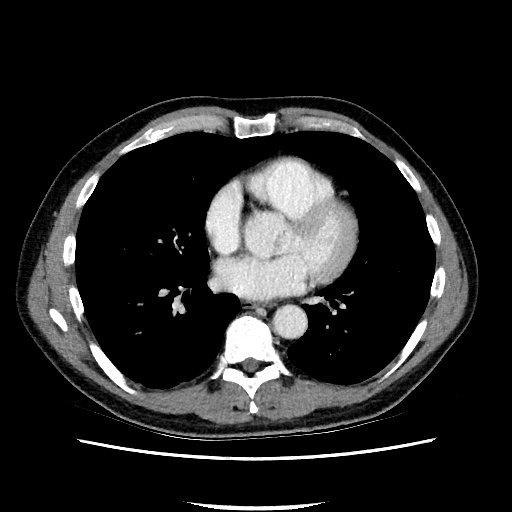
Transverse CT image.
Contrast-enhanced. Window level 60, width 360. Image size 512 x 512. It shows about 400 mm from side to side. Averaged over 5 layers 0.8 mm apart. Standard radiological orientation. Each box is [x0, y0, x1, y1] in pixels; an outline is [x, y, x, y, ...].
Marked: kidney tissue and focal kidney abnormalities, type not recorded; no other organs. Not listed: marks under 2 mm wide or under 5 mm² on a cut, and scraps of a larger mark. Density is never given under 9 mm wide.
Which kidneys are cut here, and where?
No kidney is on this slice, which lies about 11 cm above the level of the kidneys.
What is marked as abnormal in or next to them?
None.